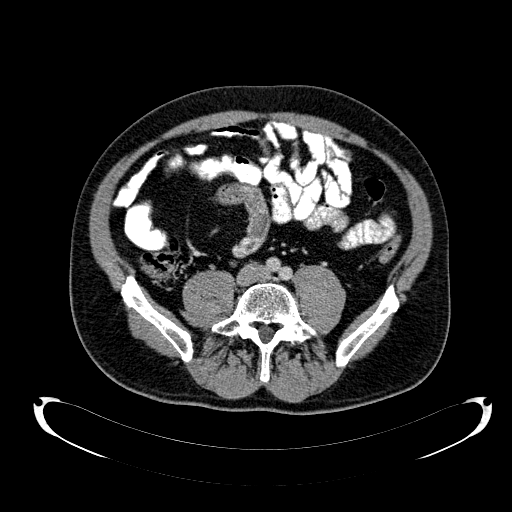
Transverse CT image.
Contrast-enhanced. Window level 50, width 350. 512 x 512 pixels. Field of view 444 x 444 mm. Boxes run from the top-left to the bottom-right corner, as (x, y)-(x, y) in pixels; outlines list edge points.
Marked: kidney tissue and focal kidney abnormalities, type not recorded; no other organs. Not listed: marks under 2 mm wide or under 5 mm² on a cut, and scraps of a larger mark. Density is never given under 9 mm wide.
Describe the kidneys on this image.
This slice is about 3 cm below the level of the kidneys and shows no kidney.